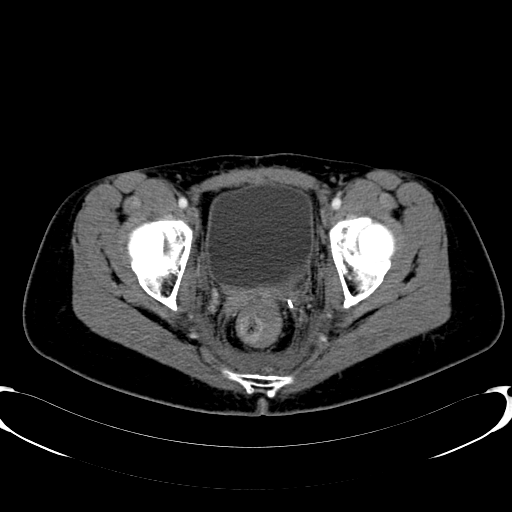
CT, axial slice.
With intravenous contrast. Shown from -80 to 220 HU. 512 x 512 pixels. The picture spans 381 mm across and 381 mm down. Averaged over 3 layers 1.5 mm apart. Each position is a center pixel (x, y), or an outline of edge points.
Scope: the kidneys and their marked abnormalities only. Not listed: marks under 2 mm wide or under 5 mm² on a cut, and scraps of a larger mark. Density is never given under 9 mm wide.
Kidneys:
This slice is about 14 cm below the level of the kidneys and shows no kidney.